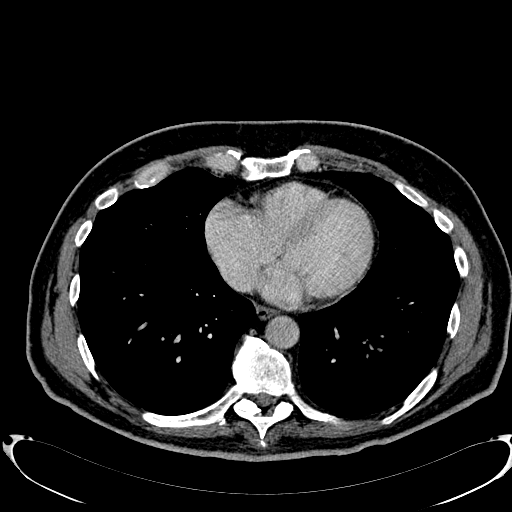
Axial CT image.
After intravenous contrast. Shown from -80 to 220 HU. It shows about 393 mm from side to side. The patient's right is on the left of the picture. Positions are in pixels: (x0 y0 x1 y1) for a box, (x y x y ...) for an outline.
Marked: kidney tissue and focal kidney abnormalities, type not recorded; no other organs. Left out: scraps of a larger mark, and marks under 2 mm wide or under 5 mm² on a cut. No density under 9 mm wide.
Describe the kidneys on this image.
The slice lies above the level of the kidneys, by about 10 cm; no kidney tissue is cut.